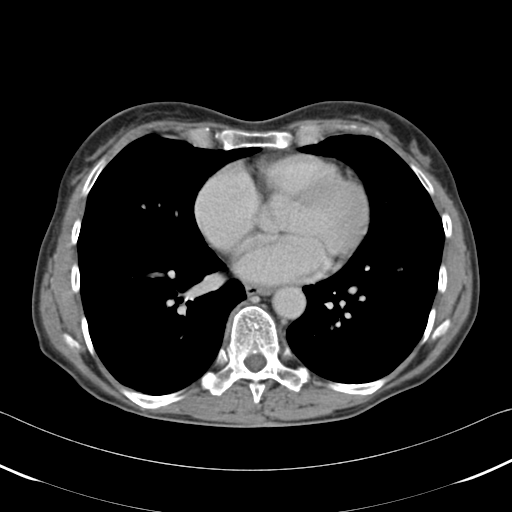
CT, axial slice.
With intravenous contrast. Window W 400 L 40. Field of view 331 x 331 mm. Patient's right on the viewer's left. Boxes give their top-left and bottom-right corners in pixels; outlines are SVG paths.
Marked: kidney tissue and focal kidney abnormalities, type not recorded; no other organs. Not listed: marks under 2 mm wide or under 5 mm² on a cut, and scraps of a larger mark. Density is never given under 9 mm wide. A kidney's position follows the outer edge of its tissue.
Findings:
No kidney is on this slice, which lies about 9 cm above the level of the kidneys.